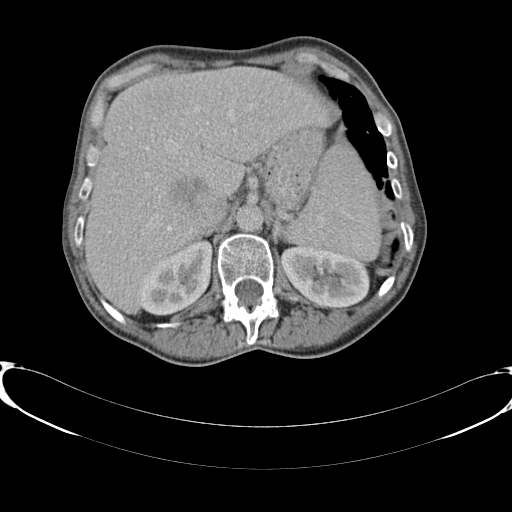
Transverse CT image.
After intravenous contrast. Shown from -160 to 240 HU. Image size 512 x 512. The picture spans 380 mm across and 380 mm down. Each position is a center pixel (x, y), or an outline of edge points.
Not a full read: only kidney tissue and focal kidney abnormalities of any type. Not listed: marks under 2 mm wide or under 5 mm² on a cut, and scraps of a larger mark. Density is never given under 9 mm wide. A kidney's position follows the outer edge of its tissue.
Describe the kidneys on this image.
Right kidney tissue: outline (199, 241) (202, 243) (206, 241) (210, 245) (212, 244) (211, 277) (209, 284) (206, 290) (203, 292) (203, 294) (195, 301) (193, 305) (187, 307) (185, 310) (179, 310) (177, 313) (174, 314) (151, 314) (149, 311) (144, 309) (143, 304) (140, 300) (140, 290) (143, 286) (144, 278) (160, 261) (166, 259) (167, 257) (176, 255) (178, 252) (189, 247) (190, 245) (198, 243), cut through its upper third. Left kidney tissue: outline (296, 247) (321, 249) (327, 252) (336, 253) (338, 255) (354, 260) (362, 265) (368, 275) (369, 283) (368, 293) (364, 299) (353, 306) (344, 308) (319, 306) (315, 305) (309, 299) (307, 299) (294, 286) (291, 279) (285, 273) (282, 266) (281, 257) (283, 252) (287, 249), at the level of its upper third.
No focal lesion is recorded in either kidney on this cut.